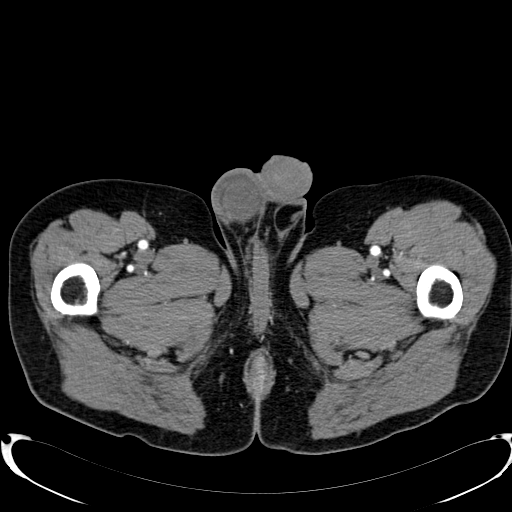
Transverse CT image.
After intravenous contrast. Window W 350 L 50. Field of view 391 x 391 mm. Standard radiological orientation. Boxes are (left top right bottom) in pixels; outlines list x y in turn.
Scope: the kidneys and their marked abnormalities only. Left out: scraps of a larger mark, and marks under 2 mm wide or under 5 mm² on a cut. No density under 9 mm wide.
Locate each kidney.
The slice lies below the level of the kidney, by roughly 25 cm; no kidney tissue is cut.
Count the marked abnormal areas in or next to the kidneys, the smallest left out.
None.